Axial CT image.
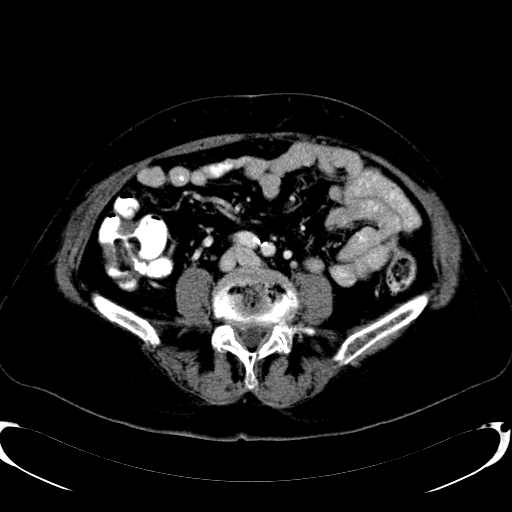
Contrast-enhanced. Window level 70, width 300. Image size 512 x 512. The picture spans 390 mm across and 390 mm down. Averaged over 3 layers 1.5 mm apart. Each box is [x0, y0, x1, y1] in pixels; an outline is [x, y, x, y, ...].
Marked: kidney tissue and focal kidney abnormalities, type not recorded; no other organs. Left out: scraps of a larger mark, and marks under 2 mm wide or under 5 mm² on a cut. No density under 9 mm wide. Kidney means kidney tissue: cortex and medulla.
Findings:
No kidney is on this slice, which lies less than 3 cm below the level of the kidney.